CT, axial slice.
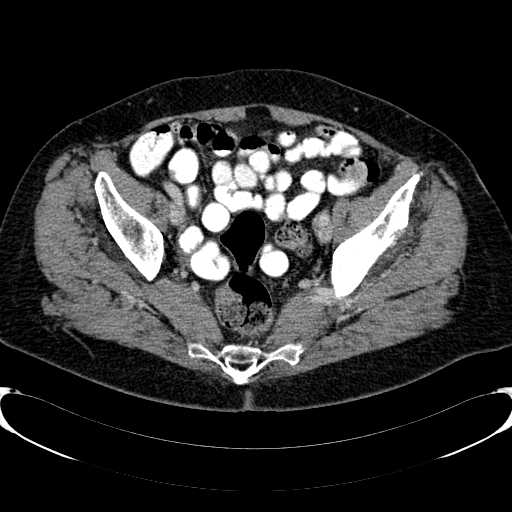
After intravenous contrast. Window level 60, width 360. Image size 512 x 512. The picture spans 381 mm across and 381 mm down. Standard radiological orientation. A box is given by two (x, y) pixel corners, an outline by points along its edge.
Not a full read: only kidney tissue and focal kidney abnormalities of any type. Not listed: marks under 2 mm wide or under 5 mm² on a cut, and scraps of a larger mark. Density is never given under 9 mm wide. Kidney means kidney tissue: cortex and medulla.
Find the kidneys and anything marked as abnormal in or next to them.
This slice is roughly 9 cm below the level of the kidneys and shows no kidney.